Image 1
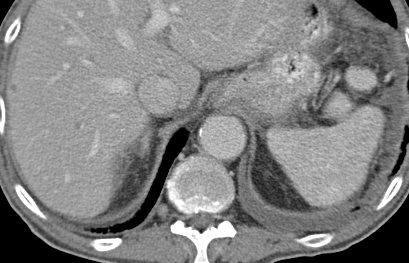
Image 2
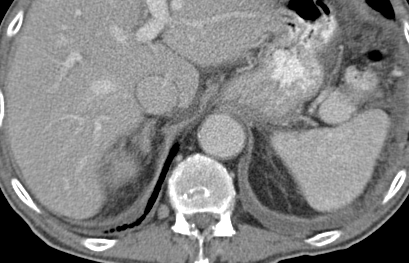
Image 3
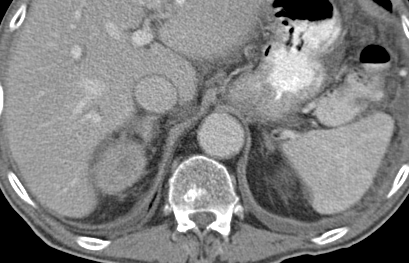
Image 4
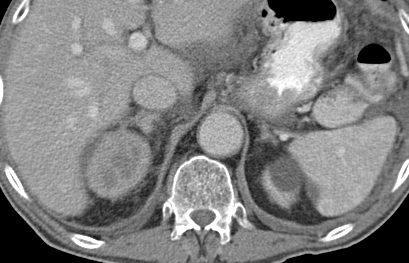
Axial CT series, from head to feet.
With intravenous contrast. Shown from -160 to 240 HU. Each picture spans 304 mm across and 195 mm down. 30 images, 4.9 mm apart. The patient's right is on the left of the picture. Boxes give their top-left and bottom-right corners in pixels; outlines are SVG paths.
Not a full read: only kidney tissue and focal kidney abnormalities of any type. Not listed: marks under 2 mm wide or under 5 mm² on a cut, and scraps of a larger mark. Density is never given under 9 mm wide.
Right kidney: first seen on image 2. The left kidney comes into view on image 4. On image 3, right kidney x1=92 y1=136 x2=147 y2=193. An abnormality on the left continues beyond image 4.
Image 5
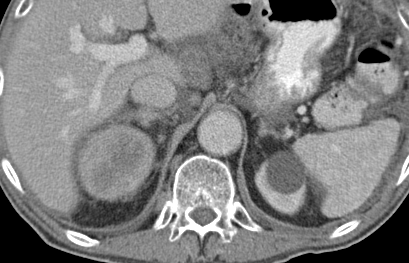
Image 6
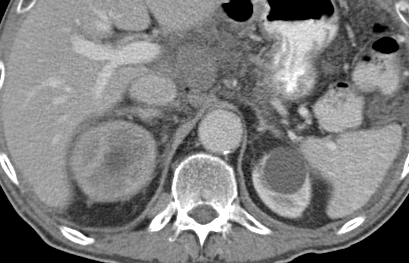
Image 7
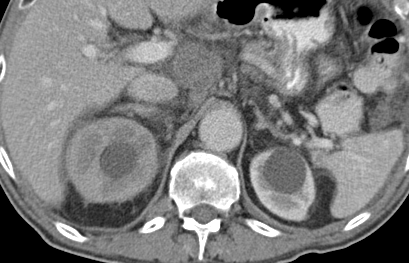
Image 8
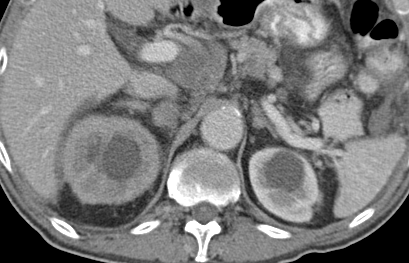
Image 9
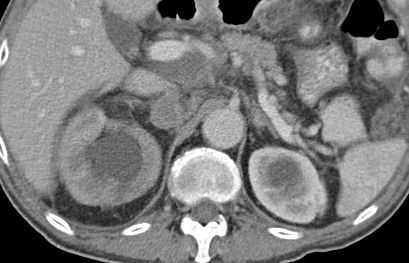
Image 5: right kidney x1=77 y1=124 x2=153 y2=200 and left kidney outline M264 162H266L265 174L267 180L269 184L279 193L285 195H291L297 192L301 188L305 177L307 178L306 189L300 207L296 213L292 215H286L273 210L260 195L255 185V177L258 169Z. 37 x 32 mm abnormality of the left kidney, anterior upper pole, seen from image 3 to 9; on image 7 it is at outline M278 147H288L297 150L304 159L307 166V179L303 187L292 195L277 193L271 189L267 185L263 174V165L266 158L274 149Z; attenuation near 5 HU, near water density, hypodense to the adjacent parenchyma (95 HU).
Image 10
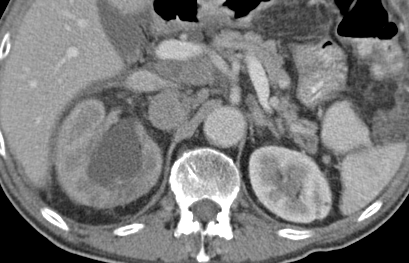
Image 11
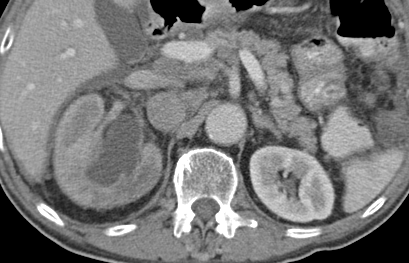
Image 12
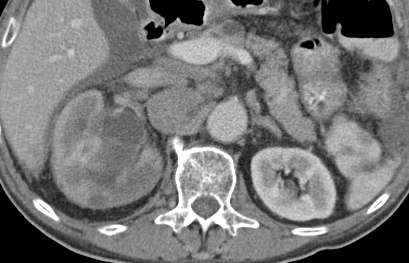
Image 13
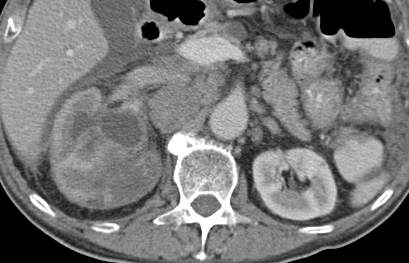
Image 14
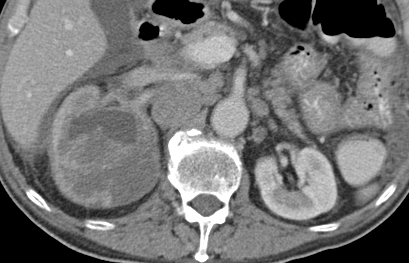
On image 13, right kidney outline M86 88H95L100 92L101 96V108L97 118L91 123V126L96 134L87 137L76 146L72 156L65 167V175L70 184L83 196L88 203L95 206H100L102 207L101 209H89L91 208L80 206L79 203L72 200L59 188L53 176L51 151L49 149L48 144L50 127L53 124V120L58 111L72 95Z and left kidney x1=251 y1=146 x2=339 y2=222. The left kidney has an abnormality of 5 x 3 mm, posterolateral part, at the junction of the interpolar region and upper pole, seen on image 10, x1=324 y1=201 x2=330 y2=207. Abnormality of the left kidney, posterolateral upper pole, 7 x 6 mm, seen on image 10, x1=315 y1=210 x2=322 y2=216. An abnormality on the right continues beyond image 14.
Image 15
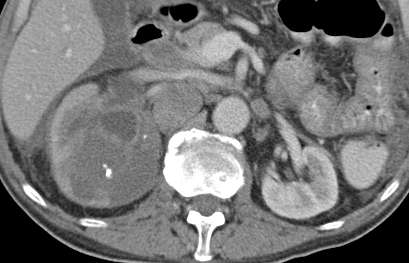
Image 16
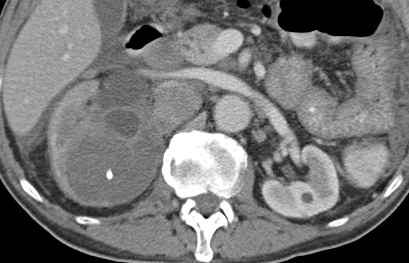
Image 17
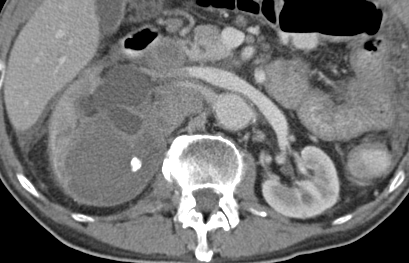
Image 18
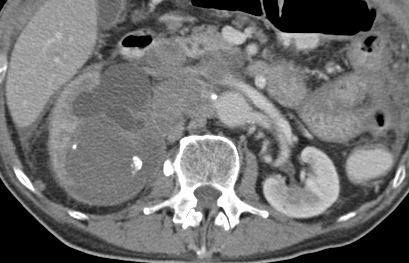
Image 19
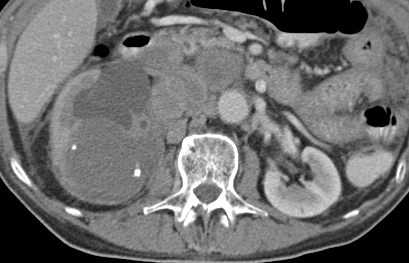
On image 17, right kidney outline M94 67L101 70L100 85L97 87L96 91L92 95L84 98L78 104V115L72 122L62 126L56 137V162L68 186L76 195L74 197L66 191L52 173L49 161L48 122L50 121V117L54 110L56 101L58 100L67 86L75 80H77L86 69Z and left kidney x1=261 y1=144 x2=341 y2=221. Abnormality of the left kidney, interpolar region, 6 x 4 mm, seen on image 17, x1=301 y1=193 x2=312 y2=201. An abnormality on the right continues beyond image 19.
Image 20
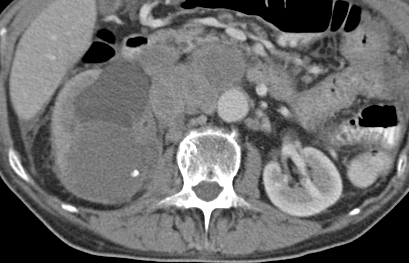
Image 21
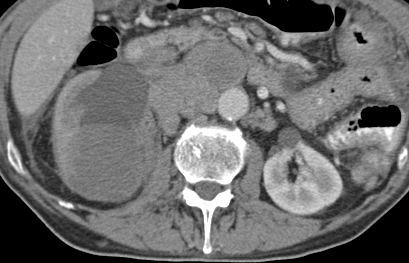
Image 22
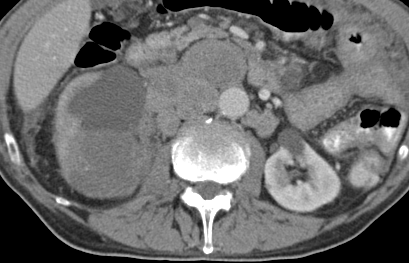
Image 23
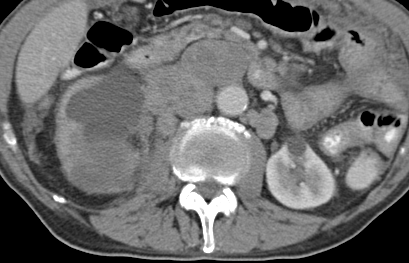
Image 20: left kidney x1=262 y1=145 x2=345 y2=219. The left kidney has an abnormality of 6 x 5 mm, medial part, at the junction of the lower pole and interpolar region, on image 22 at x1=265 y1=184 x2=271 y2=190. An abnormality on the right continues beyond image 23. A further abnormality on the left goes on past image 23.
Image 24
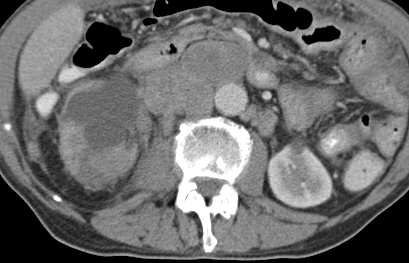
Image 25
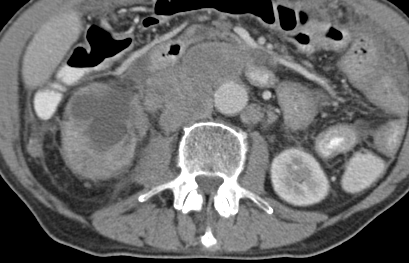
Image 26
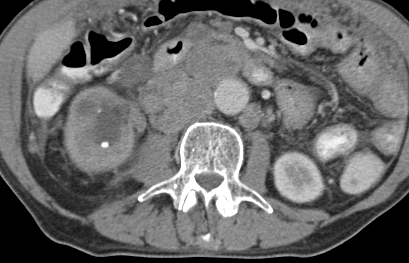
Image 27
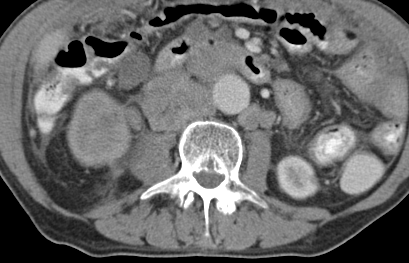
On image 25, right kidney x1=61 y1=80 x2=138 y2=180 and left kidney x1=269 y1=145 x2=332 y2=207. The left kidney has an abnormality of 22 x 16 mm, anterior lower pole, seen from image 20 to 24; on image 22 it is at x1=277 y1=128 x2=305 y2=156; about 10 HU inside, near water density, darker than the nearby kidney tissue (about 110 HU). The right kidney has an abnormality of 85 x 75 mm, on images 11 to 24, widest on image 17 at outline M98 113H108L116 125L121 130L130 135L134 134L145 122L149 120H157L161 122L163 125L166 135V149L162 155L158 168L149 184L138 195L133 196L126 202L107 207H96L84 204L77 200L74 197L76 195L68 187L56 163L55 143L56 136L60 127L64 124L71 122L78 114L92 116Z; average density 35 HU, darker than the nearby kidney tissue (about 65 HU), with spots above 300 HU. 5 x 4 mm abnormality of the right kidney, on image 25 at x1=63 y1=116 x2=70 y2=122.
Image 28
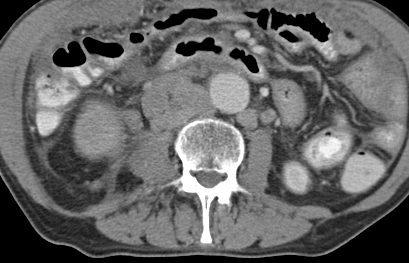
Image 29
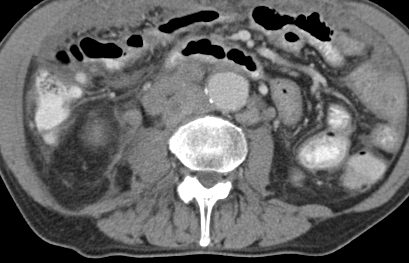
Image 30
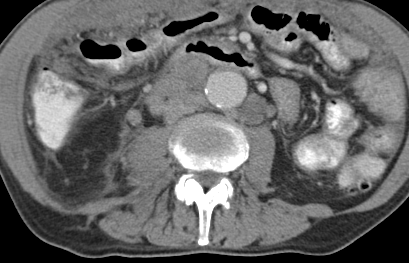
Image 29: right kidney x1=83 y1=121 x2=106 y2=146 and left kidney x1=288 y1=167 x2=306 y2=188. Left kidney: last seen on image 29. The right kidney ends on image 29.
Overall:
Right kidney: about 240 mL of kidney tissue, two marked abnormalities.
The left kidney measures about 12.5 cm from pole to pole (tissue volume about 200 mL), with six marked abnormalities seen on these images.